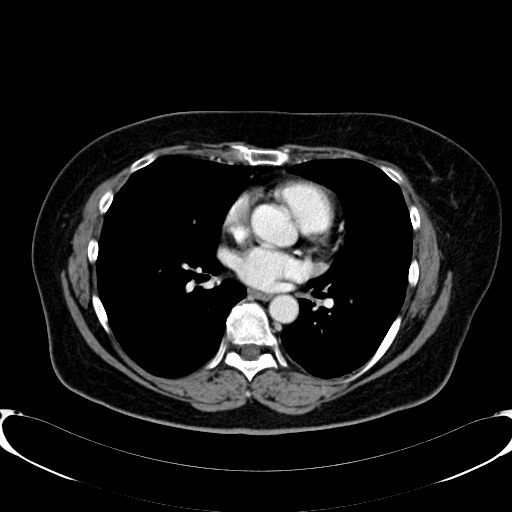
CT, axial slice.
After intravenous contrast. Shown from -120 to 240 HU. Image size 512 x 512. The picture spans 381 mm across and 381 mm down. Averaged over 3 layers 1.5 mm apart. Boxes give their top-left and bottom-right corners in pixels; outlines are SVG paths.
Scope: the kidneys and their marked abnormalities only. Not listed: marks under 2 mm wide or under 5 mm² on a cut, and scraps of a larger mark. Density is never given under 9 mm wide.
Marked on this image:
This slice is roughly 13 cm above the level of the kidneys and shows no kidney.